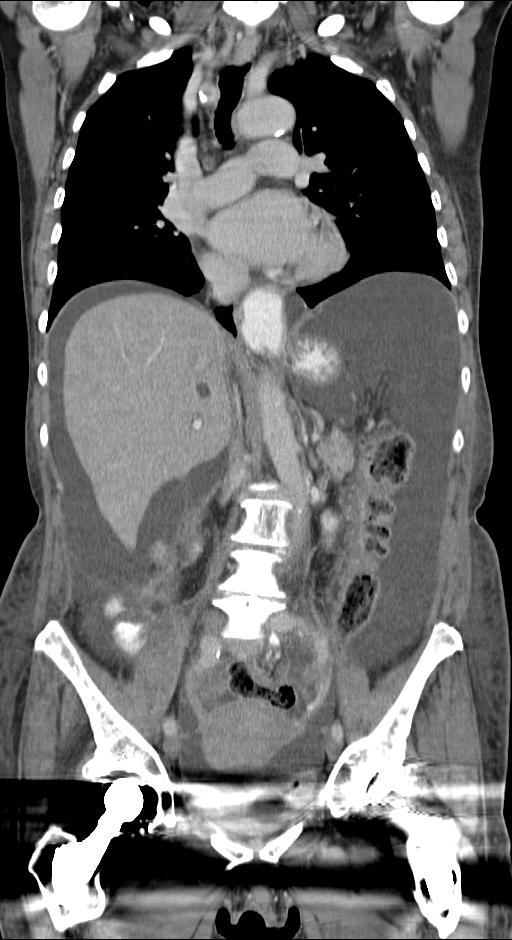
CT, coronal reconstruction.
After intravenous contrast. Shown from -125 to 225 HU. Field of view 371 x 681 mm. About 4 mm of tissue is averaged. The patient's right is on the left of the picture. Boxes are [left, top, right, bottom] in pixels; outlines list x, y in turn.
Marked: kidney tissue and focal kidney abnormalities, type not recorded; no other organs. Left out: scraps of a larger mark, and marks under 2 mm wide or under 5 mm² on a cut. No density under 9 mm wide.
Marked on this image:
Right kidney [190, 542, 202, 557]. Left kidney tissue: outline [327, 512, 334, 512, 336, 514, 336, 519, 337, 520, 336, 529, 334, 532, 335, 542, 334, 545, 330, 548, 326, 544, 326, 531, 324, 529, 322, 523, 323, 515].
No focal abnormality is recorded in either kidney on this cut.